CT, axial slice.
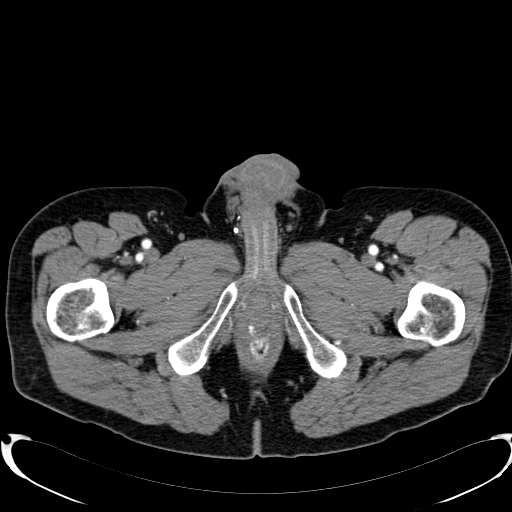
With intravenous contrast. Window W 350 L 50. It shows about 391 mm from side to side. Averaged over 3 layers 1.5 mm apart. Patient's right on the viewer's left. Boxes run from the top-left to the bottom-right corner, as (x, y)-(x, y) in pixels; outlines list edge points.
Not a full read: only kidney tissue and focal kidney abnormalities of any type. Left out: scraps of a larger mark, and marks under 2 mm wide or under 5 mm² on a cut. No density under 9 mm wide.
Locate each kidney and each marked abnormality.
No kidney is on this slice, which lies about 22 cm below the level of the kidney.